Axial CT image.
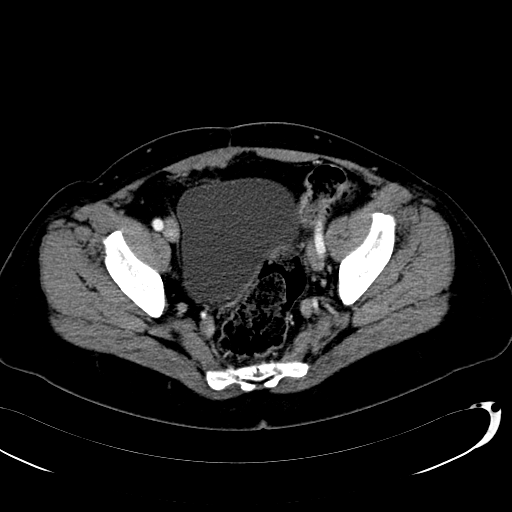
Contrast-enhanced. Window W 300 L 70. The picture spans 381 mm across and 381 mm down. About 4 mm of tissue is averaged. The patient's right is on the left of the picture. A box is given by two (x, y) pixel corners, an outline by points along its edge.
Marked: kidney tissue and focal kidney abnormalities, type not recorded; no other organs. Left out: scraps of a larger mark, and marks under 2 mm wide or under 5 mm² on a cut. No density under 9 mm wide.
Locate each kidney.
This slice is about 10 cm below the level of the kidneys and shows no kidney.
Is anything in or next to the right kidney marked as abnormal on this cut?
No.
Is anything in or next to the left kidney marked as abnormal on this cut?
No.